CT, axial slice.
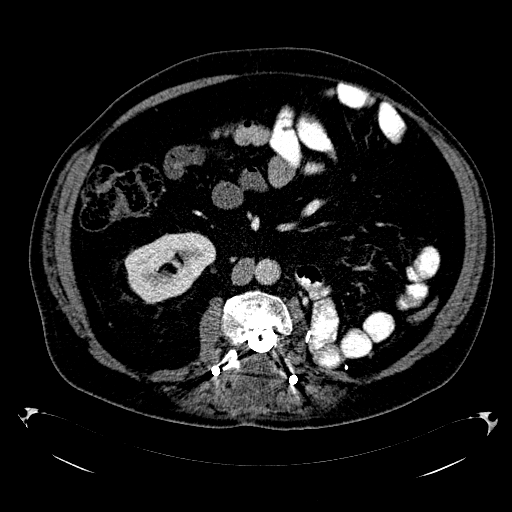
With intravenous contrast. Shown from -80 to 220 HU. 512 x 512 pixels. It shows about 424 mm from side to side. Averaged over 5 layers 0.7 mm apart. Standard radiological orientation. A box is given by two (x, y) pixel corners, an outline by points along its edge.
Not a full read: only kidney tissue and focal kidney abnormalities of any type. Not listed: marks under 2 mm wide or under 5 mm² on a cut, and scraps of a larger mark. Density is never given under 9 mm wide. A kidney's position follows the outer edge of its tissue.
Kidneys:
Right kidney tissue: outline (182, 233) (197, 233) (209, 239) (216, 252) (216, 258) (202, 271) (192, 284) (178, 296) (169, 300) (159, 302) (146, 301) (129, 287) (127, 269) (125, 266) (125, 260) (127, 256) (129, 255) (130, 257) (141, 247) (164, 237) (166, 234); the slice crosses its lower pole. There is no left kidney.